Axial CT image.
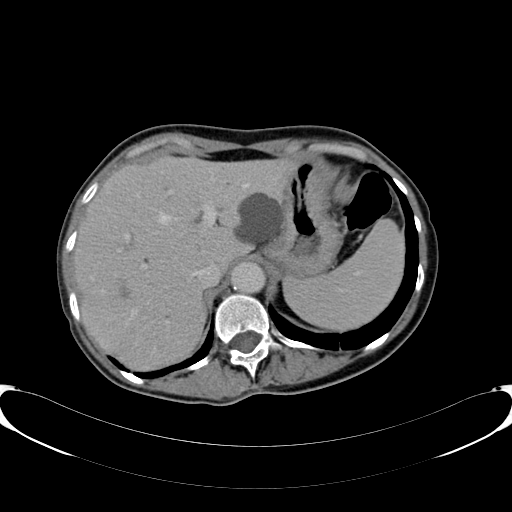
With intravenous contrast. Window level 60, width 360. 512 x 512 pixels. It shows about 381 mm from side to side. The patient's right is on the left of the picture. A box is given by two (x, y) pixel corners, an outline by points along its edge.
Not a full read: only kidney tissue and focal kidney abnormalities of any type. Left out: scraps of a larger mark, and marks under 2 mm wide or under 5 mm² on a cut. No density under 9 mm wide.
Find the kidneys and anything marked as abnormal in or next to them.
This slice is less than 3 cm above the level of the kidneys and shows no kidney.